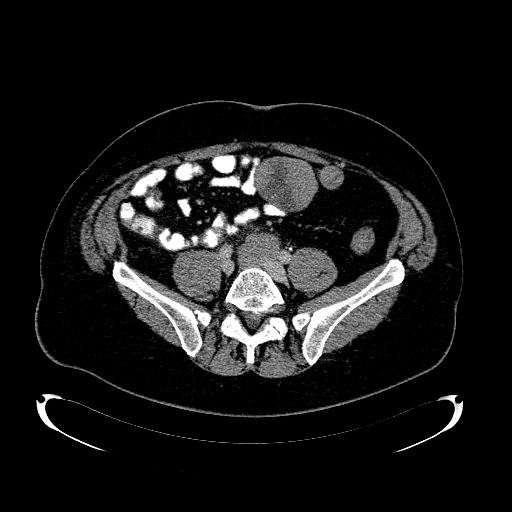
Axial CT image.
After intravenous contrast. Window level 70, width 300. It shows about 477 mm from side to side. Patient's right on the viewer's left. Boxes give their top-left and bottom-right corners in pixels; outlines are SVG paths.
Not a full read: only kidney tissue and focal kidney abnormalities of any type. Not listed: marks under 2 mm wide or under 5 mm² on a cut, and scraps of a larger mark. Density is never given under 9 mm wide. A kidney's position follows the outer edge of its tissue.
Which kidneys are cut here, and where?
No kidney is on this slice, which lies roughly 8 cm below the level of the kidneys.
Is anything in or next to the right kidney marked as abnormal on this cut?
No.
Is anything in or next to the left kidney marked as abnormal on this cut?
No.